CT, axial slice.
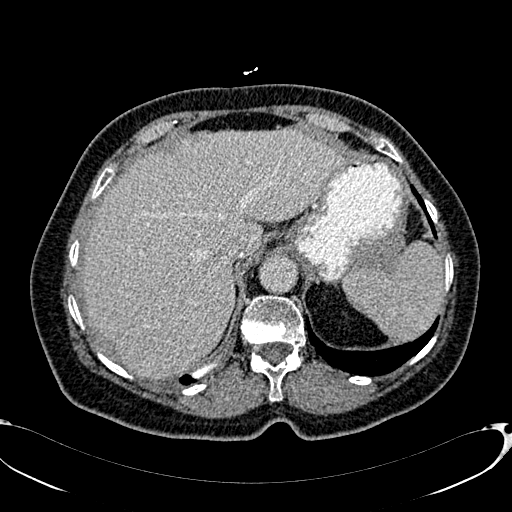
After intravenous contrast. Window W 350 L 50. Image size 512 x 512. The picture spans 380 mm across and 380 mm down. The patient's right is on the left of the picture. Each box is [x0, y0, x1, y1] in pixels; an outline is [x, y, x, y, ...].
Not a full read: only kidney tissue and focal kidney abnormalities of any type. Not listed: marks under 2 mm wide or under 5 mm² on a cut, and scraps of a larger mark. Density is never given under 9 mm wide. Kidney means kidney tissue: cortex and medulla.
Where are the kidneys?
No kidney is on this slice, which lies about 3 cm above the level of the kidneys.
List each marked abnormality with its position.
None.